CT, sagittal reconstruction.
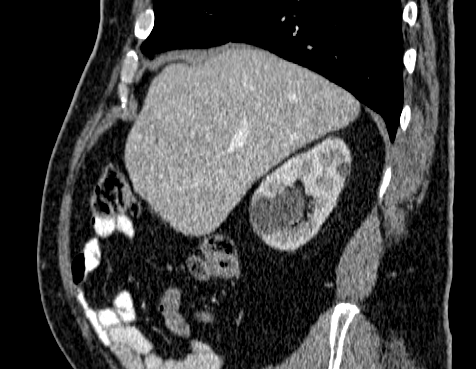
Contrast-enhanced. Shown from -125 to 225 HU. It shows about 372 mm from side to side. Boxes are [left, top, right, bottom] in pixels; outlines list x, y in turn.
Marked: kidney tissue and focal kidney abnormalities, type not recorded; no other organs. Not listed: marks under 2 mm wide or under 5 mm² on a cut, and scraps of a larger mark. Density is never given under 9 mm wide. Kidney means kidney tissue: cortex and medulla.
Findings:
Right kidney tissue: outline [326, 138, 338, 138, 344, 142, 348, 148, 349, 161, 342, 162, 335, 167, 340, 176, 347, 176, 343, 184, 342, 192, 336, 201, 332, 213, 315, 236, 290, 252, 281, 252, 265, 244, 262, 239, 254, 232, 252, 223, 261, 232, 265, 234, 272, 230, 280, 230, 282, 228, 287, 228, 289, 226, 296, 227, 301, 225, 307, 220, 312, 210, 313, 197, 308, 192, 306, 192, 305, 187, 301, 182, 296, 182, 294, 184, 295, 192, 285, 192, 277, 196, 266, 196, 264, 194, 261, 194, 251, 205, 252, 196, 258, 189, 260, 184, 273, 171, 278, 169, 289, 159, 301, 154].
The right kidney has an abnormality of 4.6 x 3.3 cm, anterior part, outline [297, 191, 300, 192, 303, 196, 306, 196, 307, 201, 305, 203, 305, 209, 298, 215, 299, 217, 297, 219, 291, 220, 291, 226, 281, 230, 274, 230, 267, 234, 259, 232, 252, 221, 251, 212, 249, 208, 254, 203, 257, 196, 259, 194, 275, 196, 283, 192]; average density 10 HU, darker than the nearby kidney tissue (about 75 HU).
Abnormality of the right kidney, posterior part, 1.4 x 1.3 cm, at [334, 160, 352, 178]; mean about 15 HU, near water density.